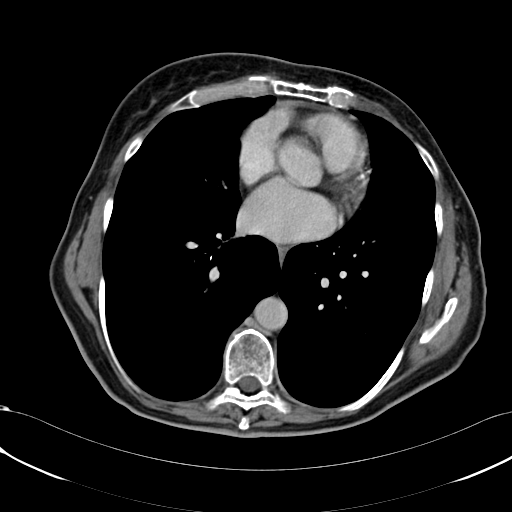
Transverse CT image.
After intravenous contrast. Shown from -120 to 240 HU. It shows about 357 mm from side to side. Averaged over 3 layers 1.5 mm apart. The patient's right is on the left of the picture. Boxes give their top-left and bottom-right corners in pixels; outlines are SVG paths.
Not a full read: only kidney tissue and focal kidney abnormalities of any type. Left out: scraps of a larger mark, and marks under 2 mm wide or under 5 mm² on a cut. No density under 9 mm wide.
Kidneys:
The slice lies above the level of the kidneys, by roughly 14 cm; no kidney tissue is cut.